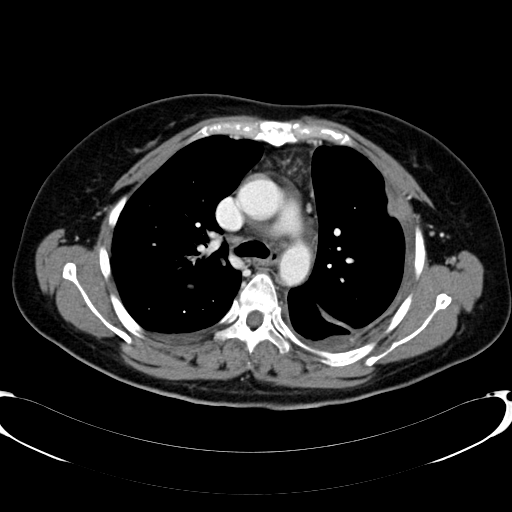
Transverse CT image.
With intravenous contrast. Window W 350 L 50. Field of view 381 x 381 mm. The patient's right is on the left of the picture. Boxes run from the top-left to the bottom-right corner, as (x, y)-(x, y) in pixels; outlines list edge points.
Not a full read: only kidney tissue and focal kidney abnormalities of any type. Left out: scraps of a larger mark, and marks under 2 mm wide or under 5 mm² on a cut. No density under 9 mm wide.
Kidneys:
No kidney is on this slice, which lies about 14 cm above the level of the kidneys.